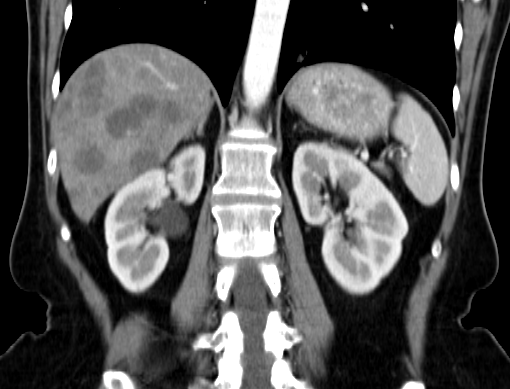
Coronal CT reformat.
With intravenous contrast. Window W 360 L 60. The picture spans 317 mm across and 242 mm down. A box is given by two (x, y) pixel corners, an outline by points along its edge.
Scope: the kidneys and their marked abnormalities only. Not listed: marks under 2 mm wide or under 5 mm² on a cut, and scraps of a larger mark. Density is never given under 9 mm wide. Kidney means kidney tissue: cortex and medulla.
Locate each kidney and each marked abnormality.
Right kidney (103, 143)-(207, 294). Left kidney tissue: (290, 141)-(410, 296).
No focal abnormality is recorded in either kidney on this cut.